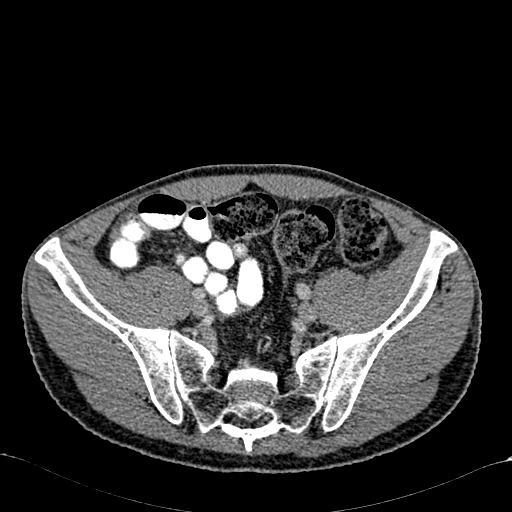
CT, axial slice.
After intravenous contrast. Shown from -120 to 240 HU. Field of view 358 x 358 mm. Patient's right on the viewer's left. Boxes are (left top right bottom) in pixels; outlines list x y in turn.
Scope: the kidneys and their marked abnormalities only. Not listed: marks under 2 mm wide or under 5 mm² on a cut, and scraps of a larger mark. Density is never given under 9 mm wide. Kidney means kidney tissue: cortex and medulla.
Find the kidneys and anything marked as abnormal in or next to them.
This slice is about 9 cm below the level of the kidney and shows no kidney.